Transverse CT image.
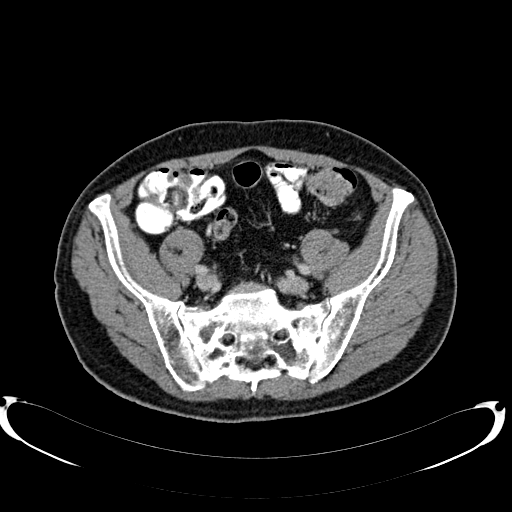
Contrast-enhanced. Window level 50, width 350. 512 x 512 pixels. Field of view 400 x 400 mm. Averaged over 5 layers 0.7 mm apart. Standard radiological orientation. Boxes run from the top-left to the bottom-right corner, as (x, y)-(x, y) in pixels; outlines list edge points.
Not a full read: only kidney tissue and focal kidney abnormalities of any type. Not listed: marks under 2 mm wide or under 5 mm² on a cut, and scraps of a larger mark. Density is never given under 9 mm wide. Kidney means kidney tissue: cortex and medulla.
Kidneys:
The slice lies below the level of the kidneys, by about 9 cm; no kidney tissue is cut.